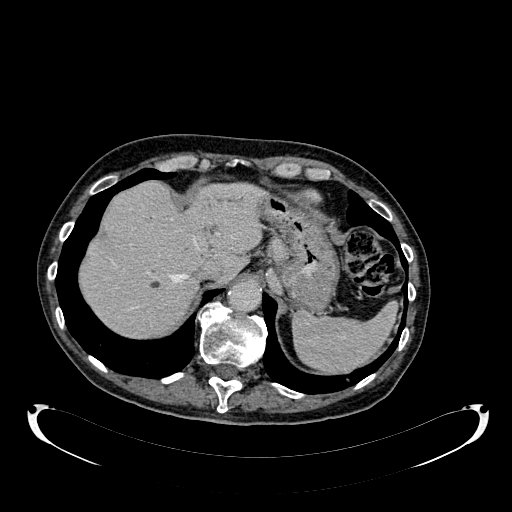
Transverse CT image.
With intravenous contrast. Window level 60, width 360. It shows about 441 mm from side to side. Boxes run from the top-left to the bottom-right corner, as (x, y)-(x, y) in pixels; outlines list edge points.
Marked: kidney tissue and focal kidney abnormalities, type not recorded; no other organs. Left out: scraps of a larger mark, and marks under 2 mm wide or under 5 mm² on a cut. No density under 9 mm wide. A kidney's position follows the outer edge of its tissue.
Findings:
No kidney is on this slice, which lies less than 3 cm above the level of the kidneys.